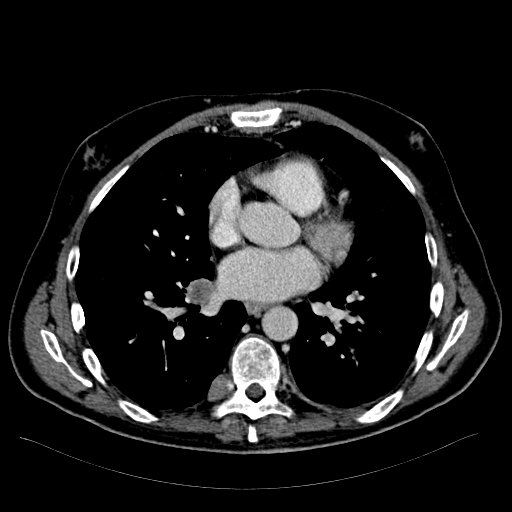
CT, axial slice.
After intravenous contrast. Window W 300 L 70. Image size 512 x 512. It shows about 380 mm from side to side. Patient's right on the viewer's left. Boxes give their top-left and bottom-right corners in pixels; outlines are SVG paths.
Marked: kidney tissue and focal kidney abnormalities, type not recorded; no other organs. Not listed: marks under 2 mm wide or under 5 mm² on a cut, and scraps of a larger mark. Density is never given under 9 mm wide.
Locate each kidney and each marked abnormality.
The slice lies above the level of the kidneys, by roughly 12 cm; no kidney tissue is cut.